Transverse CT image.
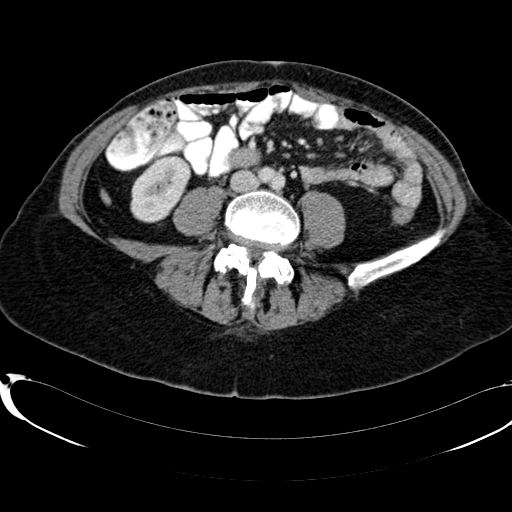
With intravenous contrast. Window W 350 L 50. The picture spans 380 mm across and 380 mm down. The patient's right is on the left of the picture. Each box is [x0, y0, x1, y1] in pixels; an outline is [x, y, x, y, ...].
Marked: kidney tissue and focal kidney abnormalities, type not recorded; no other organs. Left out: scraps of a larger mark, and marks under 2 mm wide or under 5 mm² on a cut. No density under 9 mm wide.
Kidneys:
Right kidney tissue: [130, 154, 192, 224], cut through its lower pole. The left kidney ends at about this level.
No focal abnormality is marked in the right kidney on this image.